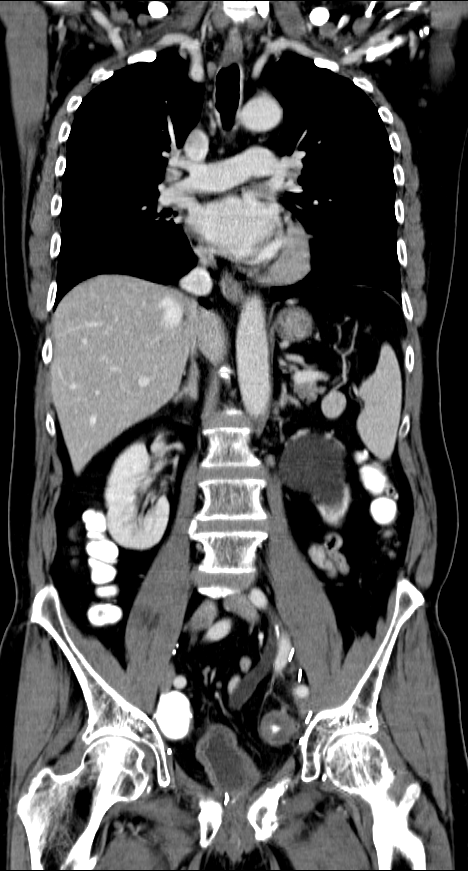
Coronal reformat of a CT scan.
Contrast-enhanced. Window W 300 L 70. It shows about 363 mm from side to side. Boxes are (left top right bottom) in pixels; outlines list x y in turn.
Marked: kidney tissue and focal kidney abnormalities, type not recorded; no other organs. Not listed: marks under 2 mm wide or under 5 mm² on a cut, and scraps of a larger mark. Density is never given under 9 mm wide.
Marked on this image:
Right kidney tissue: (104 441 172 552). Left kidney tissue: (316 486 352 527).
No focal abnormality is marked in either kidney on this image.